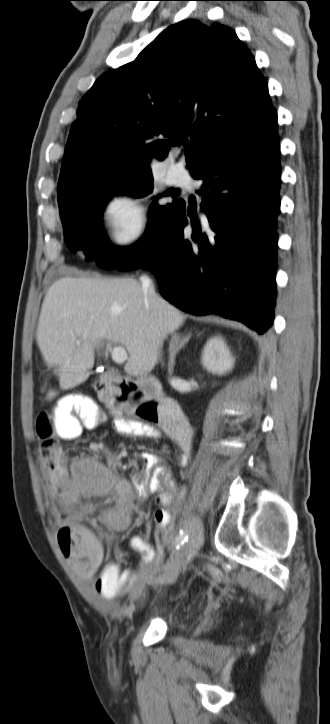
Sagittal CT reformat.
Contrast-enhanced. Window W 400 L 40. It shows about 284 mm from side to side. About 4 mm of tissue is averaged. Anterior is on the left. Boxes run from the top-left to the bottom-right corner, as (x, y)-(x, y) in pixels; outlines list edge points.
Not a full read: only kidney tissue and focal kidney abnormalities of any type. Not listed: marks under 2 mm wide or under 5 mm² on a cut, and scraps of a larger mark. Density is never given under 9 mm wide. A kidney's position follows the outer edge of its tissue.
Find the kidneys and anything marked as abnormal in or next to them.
Right kidney tissue: (199, 334)-(236, 376).
The right kidney shows no marked lesion here.